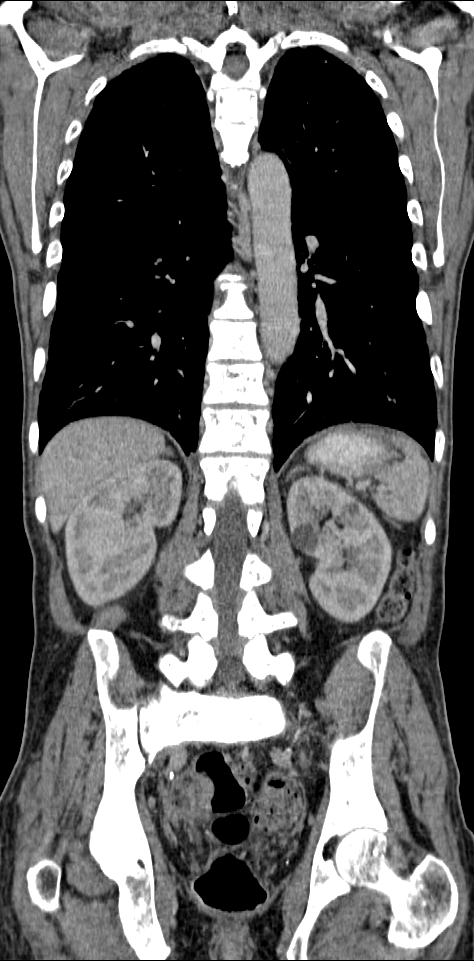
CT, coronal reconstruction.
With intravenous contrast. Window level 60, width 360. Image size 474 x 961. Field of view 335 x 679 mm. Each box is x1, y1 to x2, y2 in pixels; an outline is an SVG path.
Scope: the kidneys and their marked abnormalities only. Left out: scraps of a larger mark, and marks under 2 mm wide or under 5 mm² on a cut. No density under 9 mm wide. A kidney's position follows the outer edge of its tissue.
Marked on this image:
Right kidney tissue: outline M148 460H169L178 465L180 469L182 475V492L181 501L177 510L175 521L170 526L150 527L154 531L156 552L154 560L147 575L125 596H122L116 600L106 603L100 607H91L83 600H81L69 571L70 569L67 562L65 547L66 526L68 520L79 503L91 491L94 486H96L111 475L119 473L125 469L135 467Z. Left kidney tissue: outline M302 477H322L324 479H328L334 482L355 499L354 503L347 505L344 508V510L347 511L353 518H357L359 516L358 503L364 505L377 518L382 529L390 541L392 556L390 559L388 577L375 602L376 604L370 610L369 613H367L358 622H355L353 624H346L328 613L327 610L315 598L312 591L308 587L310 576L312 573L316 571V567L320 562L314 556H310L305 553L309 549H312L315 546L317 542V536L313 532L312 526L310 524H303L297 528L293 533L289 524L287 509V499L290 493L291 486L294 482Z.
20 x 19 mm lesion of the left kidney, medial part, at x1=290 y1=523 x2=318 y2=553; mean about 10 HU, close to water in density, hypodense to the adjacent parenchyma (80 HU). Lesion of the left kidney, lateral part, 12 x 11 mm, at x1=343 y1=500 x2=360 y2=519; average density 30 HU, darker than the nearby kidney tissue (about 85 HU).